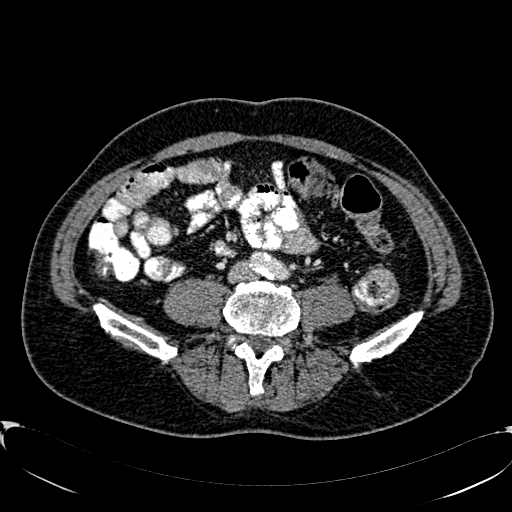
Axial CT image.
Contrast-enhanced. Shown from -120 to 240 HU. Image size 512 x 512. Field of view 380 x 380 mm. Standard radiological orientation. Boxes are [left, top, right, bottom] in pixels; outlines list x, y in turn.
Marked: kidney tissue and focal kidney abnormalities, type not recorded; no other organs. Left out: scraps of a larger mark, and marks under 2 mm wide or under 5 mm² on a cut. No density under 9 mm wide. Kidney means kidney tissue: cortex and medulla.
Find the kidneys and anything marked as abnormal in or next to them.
No kidney is on this slice, which lies about 3 cm below the level of the kidney.